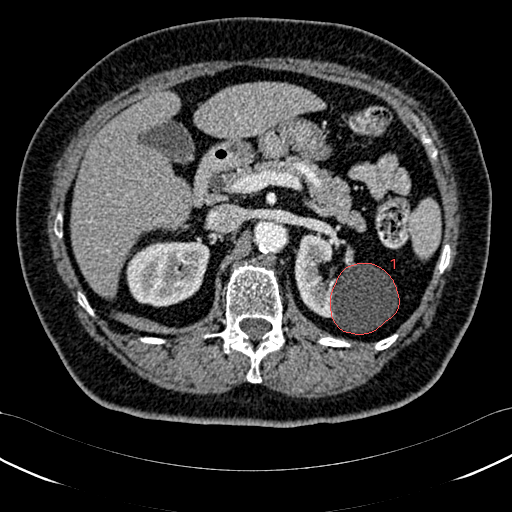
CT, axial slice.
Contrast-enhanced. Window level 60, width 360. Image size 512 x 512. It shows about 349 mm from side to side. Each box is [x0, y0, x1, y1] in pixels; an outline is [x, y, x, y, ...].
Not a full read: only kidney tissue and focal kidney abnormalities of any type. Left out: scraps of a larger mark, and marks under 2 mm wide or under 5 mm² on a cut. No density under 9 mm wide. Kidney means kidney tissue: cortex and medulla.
Right kidney tissue: [126, 240, 211, 309]; the slice crosses its upper third. Left kidney tissue: in two parts, outline [306, 236, 319, 237, 331, 246, 331, 256, 333, 258, 330, 258, 321, 263, 324, 265, 323, 279, 325, 283, 329, 286, 336, 284, 332, 296, 332, 318, 327, 316, 321, 316, 319, 313, 312, 310, 305, 303, 301, 296, 300, 289, 297, 285, 297, 280, 295, 279, 295, 264, 298, 248, 302, 239] and [341, 252, 358, 271].
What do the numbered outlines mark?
1. Focal lesion of the left kidney, 48 x 45 mm, about 5 HU inside, near water density.